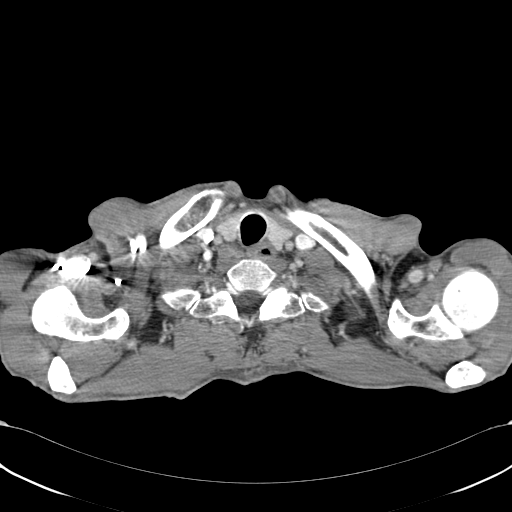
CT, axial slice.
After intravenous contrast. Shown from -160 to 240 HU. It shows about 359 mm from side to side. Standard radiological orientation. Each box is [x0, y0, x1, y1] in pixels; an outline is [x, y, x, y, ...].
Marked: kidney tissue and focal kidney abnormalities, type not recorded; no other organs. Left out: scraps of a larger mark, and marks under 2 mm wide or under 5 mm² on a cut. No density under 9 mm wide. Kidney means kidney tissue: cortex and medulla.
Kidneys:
The slice lies above the level of the kidney, by roughly 31 cm; no kidney tissue is cut.